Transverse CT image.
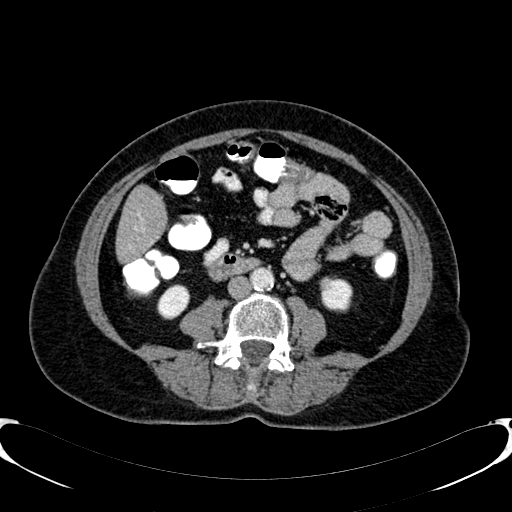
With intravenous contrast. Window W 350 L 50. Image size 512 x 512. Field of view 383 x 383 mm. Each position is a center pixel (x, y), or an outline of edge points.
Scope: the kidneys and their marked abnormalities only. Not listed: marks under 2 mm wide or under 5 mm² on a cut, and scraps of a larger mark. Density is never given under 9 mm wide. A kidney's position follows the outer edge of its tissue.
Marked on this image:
Right kidney tissue: outline (174, 285) (182, 285) (186, 287) (190, 295) (190, 303) (189, 306) (183, 313) (180, 314) (175, 319) (167, 320) (164, 319) (158, 313) (157, 302) (160, 296) (168, 288), at the level of its lower pole. Left kidney tissue: outline (323, 278) (328, 278) (332, 280) (342, 279) (351, 285) (353, 294) (350, 300) (351, 304) (347, 312) (329, 311) (324, 306) (322, 303) (322, 293) (319, 288) (320, 281), at the level of its lower pole.
No focal abnormality is recorded in the right kidney on this cut.